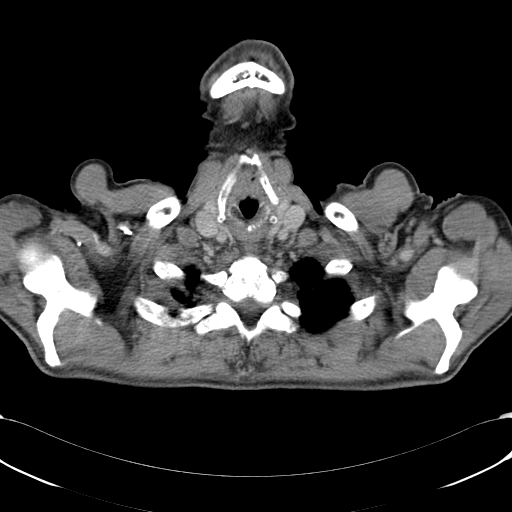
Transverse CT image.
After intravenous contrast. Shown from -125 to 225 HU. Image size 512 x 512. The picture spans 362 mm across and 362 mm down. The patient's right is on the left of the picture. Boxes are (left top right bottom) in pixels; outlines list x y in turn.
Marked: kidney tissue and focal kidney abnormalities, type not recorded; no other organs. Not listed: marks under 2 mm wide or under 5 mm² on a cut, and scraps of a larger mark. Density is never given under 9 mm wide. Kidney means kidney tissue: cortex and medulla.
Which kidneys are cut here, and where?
This slice is about 29 cm above the level of the kidneys and shows no kidney.
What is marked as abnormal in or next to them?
None.